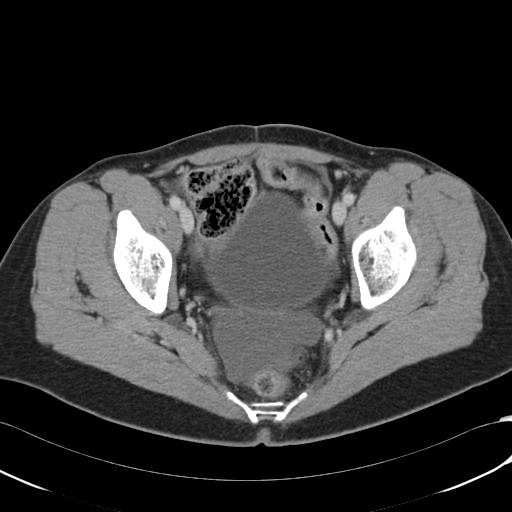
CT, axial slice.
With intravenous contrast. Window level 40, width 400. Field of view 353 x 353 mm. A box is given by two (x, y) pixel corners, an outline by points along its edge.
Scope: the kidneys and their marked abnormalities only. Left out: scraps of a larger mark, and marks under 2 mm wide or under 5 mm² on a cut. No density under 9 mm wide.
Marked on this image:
This slice is roughly 14 cm below the level of the kidneys and shows no kidney.